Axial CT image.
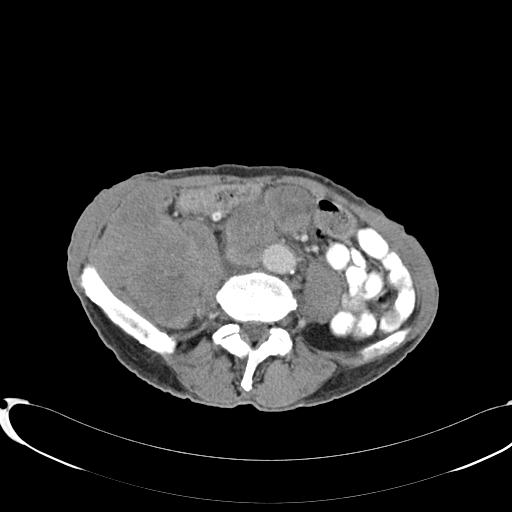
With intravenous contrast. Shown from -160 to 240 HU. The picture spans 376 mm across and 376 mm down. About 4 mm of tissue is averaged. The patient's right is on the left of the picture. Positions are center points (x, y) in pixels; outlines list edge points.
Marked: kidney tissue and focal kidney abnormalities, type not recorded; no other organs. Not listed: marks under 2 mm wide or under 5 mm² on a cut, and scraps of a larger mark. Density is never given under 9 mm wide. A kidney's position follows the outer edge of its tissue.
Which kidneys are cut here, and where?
This slice is about 4 cm below the level of the kidneys and shows no kidney.
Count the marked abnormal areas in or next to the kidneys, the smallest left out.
None.